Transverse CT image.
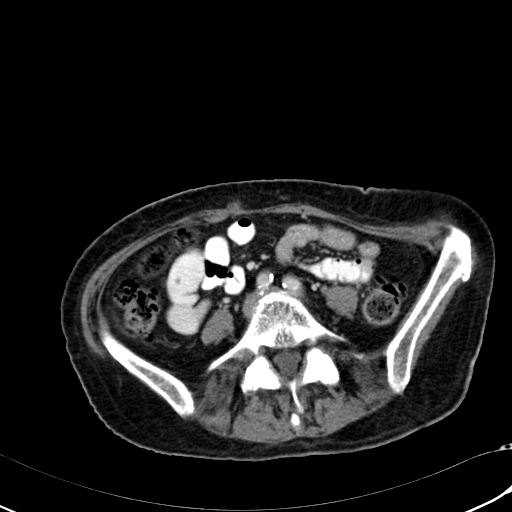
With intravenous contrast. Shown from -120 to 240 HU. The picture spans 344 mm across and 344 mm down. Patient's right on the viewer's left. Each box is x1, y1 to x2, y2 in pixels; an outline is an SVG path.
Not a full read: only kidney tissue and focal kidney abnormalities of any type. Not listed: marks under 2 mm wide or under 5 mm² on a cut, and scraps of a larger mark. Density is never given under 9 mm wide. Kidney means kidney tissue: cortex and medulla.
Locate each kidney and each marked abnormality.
The slice lies below the level of the kidneys, by roughly 3 cm; no kidney tissue is cut.